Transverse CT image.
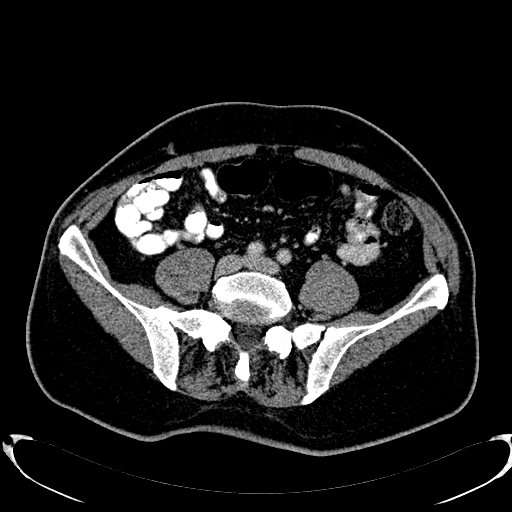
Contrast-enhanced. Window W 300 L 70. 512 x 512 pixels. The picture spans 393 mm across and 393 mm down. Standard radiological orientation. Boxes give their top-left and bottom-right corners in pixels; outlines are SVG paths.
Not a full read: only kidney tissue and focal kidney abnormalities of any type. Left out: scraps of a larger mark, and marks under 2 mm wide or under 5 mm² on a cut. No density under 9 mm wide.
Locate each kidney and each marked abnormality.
The slice lies below the level of the kidneys, by about 4 cm; no kidney tissue is cut.